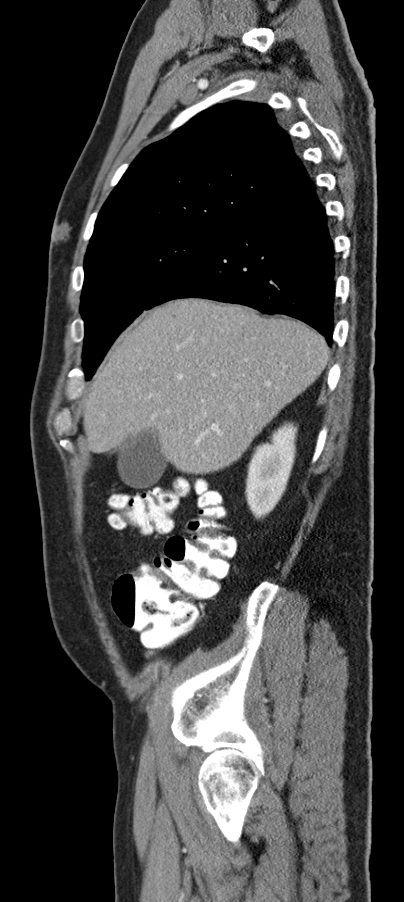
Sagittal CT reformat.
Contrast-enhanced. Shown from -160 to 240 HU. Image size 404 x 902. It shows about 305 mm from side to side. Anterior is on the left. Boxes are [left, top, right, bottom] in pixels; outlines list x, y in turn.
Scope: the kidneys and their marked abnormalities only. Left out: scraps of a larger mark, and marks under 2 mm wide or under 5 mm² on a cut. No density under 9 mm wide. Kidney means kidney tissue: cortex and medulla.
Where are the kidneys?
Right kidney tissue: [244, 421, 299, 520].
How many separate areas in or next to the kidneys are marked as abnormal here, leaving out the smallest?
None.
The right kidney shows no marked focal abnormality here.